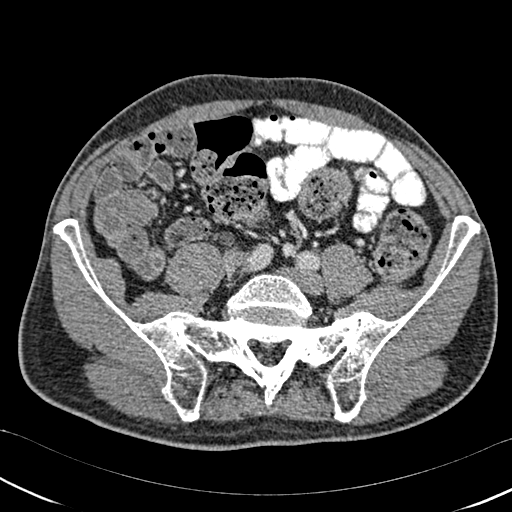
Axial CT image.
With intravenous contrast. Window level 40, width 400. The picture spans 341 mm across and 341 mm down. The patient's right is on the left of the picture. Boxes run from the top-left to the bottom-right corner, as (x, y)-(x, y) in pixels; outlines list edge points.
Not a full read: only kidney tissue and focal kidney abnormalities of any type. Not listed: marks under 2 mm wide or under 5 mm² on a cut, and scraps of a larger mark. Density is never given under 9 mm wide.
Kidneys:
The slice lies below the level of the kidneys, by roughly 7 cm; no kidney tissue is cut.